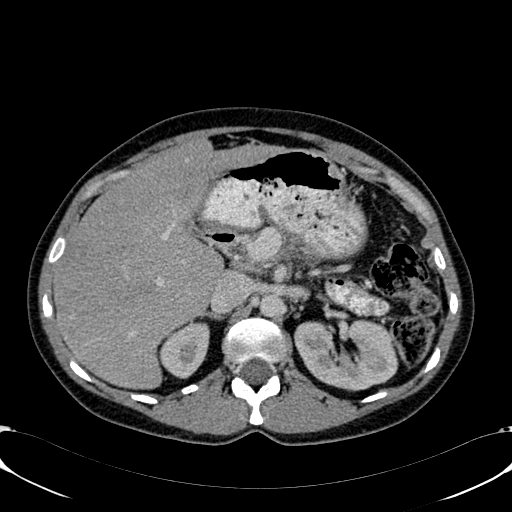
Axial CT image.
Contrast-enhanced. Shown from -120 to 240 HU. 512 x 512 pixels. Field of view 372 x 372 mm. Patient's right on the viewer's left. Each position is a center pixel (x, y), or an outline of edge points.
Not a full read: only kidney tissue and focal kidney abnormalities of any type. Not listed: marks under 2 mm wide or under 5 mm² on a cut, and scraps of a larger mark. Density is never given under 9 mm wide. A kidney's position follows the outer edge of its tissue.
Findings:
Right kidney tissue: outline (195, 323) (204, 323) (209, 327) (209, 348) (199, 369) (189, 377) (181, 379) (169, 372) (162, 365) (160, 360) (161, 346) (163, 342) (171, 334) (186, 326); the slice crosses its upper pole. Left kidney tissue: outline (356, 321) (367, 321) (377, 324) (388, 333) (393, 343) (394, 355) (397, 361) (397, 368) (395, 373) (389, 380) (383, 383) (372, 385) (364, 390) (355, 391) (349, 389) (341, 389) (318, 380) (310, 368) (305, 364) (296, 349) (294, 343) (294, 332) (299, 326) (306, 322) (320, 322) (330, 331) (334, 339) (332, 339) (330, 341) (335, 342) (337, 357) (345, 357) (351, 362) (355, 362) (360, 355) (360, 351) (357, 345) (351, 340) (349, 333) (351, 325), at the level of its mid portion.
No focal abnormality is marked in either kidney on this image.